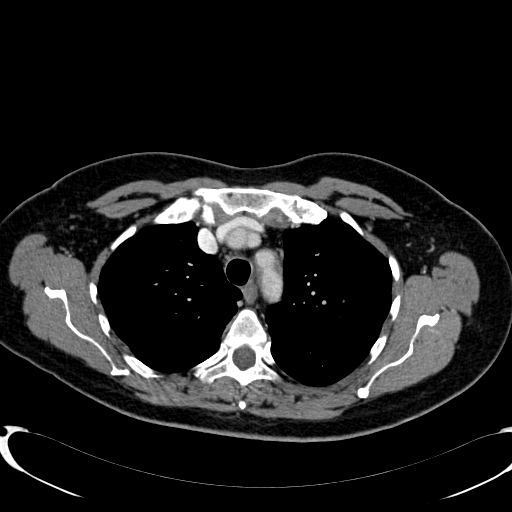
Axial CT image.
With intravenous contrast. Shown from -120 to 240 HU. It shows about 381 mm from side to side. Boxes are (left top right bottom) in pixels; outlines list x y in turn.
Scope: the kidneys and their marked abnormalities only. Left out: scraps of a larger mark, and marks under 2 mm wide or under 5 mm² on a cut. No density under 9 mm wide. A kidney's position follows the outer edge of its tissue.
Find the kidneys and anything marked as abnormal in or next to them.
The slice lies above the level of the kidneys, by roughly 20 cm; no kidney tissue is cut.